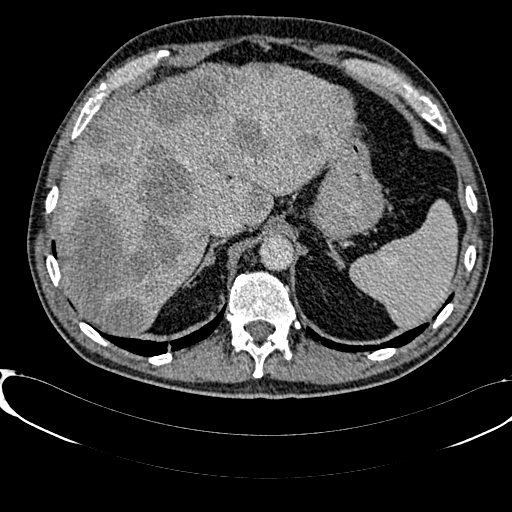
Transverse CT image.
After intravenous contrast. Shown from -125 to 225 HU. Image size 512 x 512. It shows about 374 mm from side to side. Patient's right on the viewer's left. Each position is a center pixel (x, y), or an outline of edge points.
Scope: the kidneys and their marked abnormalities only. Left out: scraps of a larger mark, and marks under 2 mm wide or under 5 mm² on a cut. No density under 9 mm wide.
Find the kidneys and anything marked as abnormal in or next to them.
This slice is less than 3 cm above the level of the kidneys and shows no kidney.